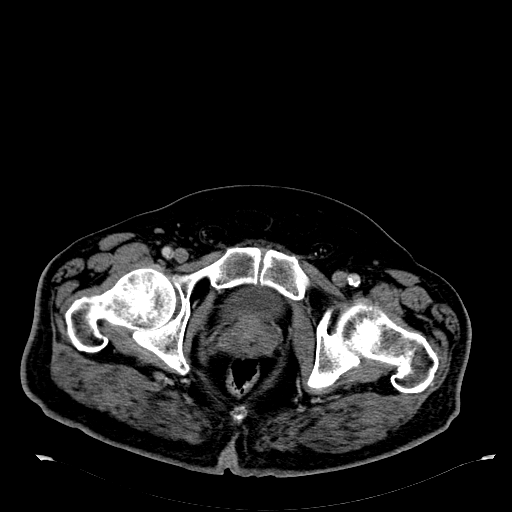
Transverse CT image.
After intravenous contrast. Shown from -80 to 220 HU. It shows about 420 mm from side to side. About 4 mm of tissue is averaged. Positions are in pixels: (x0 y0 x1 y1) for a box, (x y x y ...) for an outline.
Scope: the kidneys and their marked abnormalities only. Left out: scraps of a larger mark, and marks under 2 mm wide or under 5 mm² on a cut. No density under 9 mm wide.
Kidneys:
This slice is roughly 21 cm below the level of the kidneys and shows no kidney.